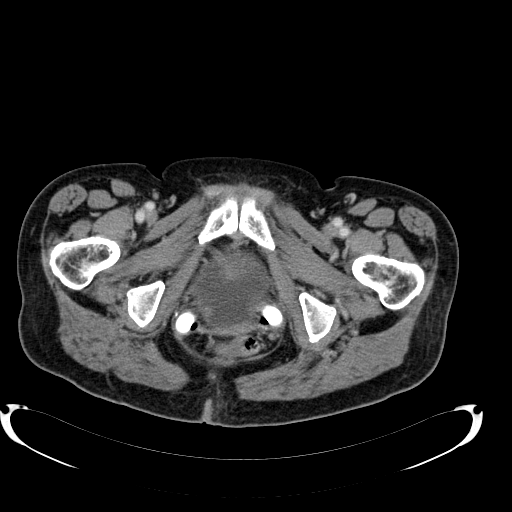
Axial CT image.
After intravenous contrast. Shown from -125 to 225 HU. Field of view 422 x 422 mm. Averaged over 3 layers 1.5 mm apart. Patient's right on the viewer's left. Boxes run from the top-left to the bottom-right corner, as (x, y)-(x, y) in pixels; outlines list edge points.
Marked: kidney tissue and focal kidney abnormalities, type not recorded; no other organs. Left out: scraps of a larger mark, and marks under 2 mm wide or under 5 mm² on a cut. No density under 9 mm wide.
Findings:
No kidney is on this slice, which lies about 21 cm below the level of the kidneys.